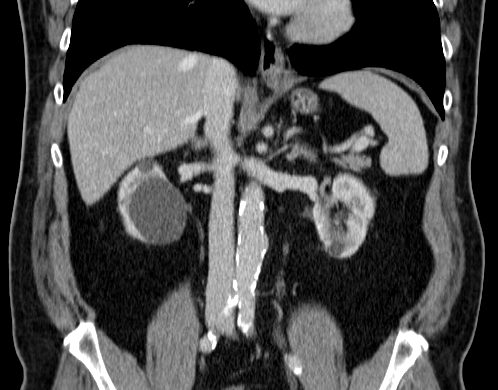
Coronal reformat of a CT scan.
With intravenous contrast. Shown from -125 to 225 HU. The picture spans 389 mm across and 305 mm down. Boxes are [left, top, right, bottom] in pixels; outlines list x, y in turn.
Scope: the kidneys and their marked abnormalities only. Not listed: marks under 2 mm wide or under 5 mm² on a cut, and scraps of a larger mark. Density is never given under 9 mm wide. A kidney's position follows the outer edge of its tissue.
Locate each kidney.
Right kidney tissue: outline [156, 165, 161, 167, 161, 170, 166, 175, 167, 180, 162, 177, 148, 177, 135, 189, 129, 201, 129, 218, 135, 223, 141, 235, 144, 238, 143, 241, 129, 235, 120, 211, 120, 206, 126, 202, 126, 200, 124, 198, 119, 200, 119, 189, 124, 178, 134, 168, 138, 168, 142, 174, 146, 174, 151, 172]. Left kidney tissue: outline [339, 175, 350, 175, 360, 180, 371, 194, 374, 202, 372, 217, 363, 244, 352, 257, 345, 259, 341, 259, 341, 255, 345, 249, 345, 245, 334, 242, 330, 244, 326, 249, 318, 235, 313, 216, 314, 206, 316, 204, 323, 209, 331, 209, 330, 218, 333, 224, 342, 233, 346, 231, 346, 213, 340, 207, 333, 206, 329, 203, 331, 186, 335, 178].
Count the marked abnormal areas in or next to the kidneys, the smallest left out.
Six.
The right kidney has a focal abnormality of 0.7 x 0.5 cm, at [118, 197, 127, 206].
Focal abnormality of the right kidney, medial part, 5.5 x 4.6 cm, outline [147, 177, 163, 177, 178, 190, 185, 200, 187, 219, 183, 232, 179, 240, 166, 246, 147, 245, 135, 224, 129, 219, 129, 200, 131, 194, 135, 188]; mean about 10 HU, near water density.
Focal abnormality of the right kidney, 1.4 x 1.4 cm, at [136, 156, 156, 176]; about 20 HU inside, lower than the kidney tissue beside it (about 85 HU).
The left kidney has a focal abnormality of 1.2 x 1.1 cm, medial part, at [316, 194, 333, 210]; mean about 25 HU, lower than the kidney tissue beside it (about 85 HU).
Focal abnormality of the left kidney, lower pole, 1.5 x 1.3 cm, at [326, 241, 346, 258]; attenuation near 5 HU, near water density.
Focal abnormality of the left kidney, at [328, 235, 336, 241]; seen only at its margin on this cut.